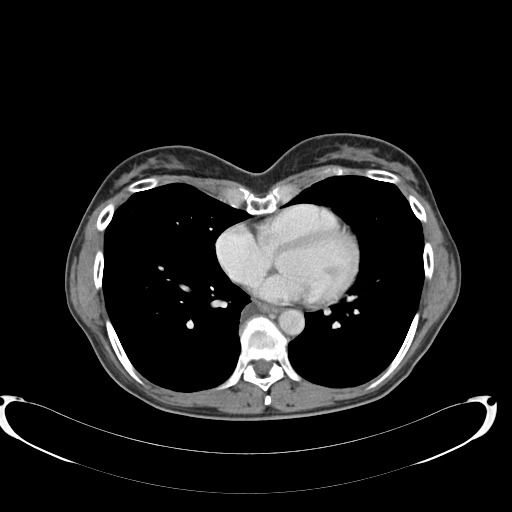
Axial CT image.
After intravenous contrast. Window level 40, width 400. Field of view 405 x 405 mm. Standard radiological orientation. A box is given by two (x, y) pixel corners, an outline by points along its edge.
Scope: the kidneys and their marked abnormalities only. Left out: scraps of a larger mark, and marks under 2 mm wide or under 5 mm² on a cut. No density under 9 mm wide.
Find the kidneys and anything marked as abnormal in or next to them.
The slice lies above the level of the kidney, by about 10 cm; no kidney tissue is cut.